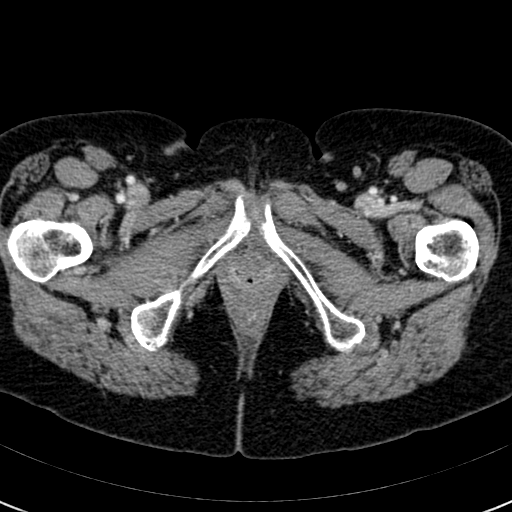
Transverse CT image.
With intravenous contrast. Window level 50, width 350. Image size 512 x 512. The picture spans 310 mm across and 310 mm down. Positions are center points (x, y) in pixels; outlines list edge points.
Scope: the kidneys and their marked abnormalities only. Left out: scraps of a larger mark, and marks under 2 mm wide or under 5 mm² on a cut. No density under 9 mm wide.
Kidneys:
No kidney is on this slice, which lies roughly 24 cm below the level of the kidneys.